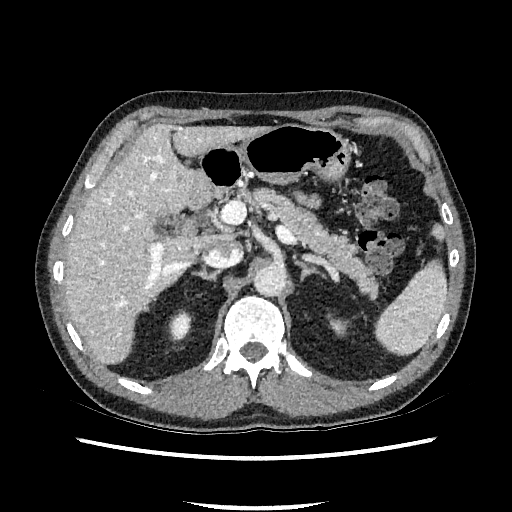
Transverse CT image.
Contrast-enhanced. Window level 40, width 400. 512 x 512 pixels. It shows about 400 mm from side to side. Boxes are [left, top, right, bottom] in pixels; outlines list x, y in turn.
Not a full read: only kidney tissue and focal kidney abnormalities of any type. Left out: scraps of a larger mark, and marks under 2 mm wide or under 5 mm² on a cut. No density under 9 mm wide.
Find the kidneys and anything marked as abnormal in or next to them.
Right kidney tissue: outline [180, 314, 187, 314, 189, 316, 191, 316, 191, 328, 189, 329, 188, 333, 182, 339, 177, 340, 170, 339, 168, 332, 169, 331, 170, 321, 175, 316]; the slice crosses its upper pole. Left kidney tissue: outline [333, 319, 334, 320, 339, 320, 344, 325, 344, 328, 346, 329, 346, 333, 344, 334, 343, 337, 338, 337, 334, 333, 334, 331, 330, 328, 329, 323, 330, 320], at the level of its upper pole.
No focal abnormality is marked in either kidney on this image.